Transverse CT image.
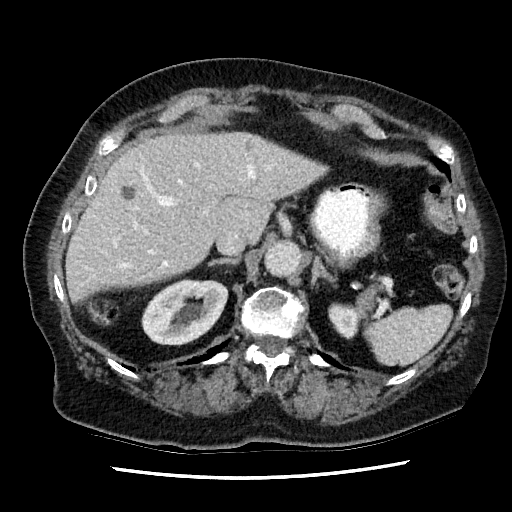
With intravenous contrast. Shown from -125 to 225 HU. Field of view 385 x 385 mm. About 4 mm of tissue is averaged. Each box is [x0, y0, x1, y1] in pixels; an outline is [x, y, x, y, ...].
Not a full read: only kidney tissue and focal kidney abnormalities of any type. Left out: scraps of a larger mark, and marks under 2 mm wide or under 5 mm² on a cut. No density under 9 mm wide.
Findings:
Right kidney tissue: [140, 279, 230, 346]. The left renal parenchyma is at [326, 302, 361, 340]; the slice crosses its upper pole.
No focal lesion is recorded in either kidney on this cut.